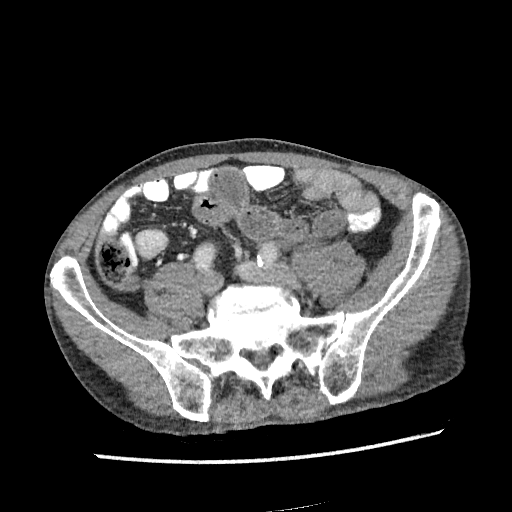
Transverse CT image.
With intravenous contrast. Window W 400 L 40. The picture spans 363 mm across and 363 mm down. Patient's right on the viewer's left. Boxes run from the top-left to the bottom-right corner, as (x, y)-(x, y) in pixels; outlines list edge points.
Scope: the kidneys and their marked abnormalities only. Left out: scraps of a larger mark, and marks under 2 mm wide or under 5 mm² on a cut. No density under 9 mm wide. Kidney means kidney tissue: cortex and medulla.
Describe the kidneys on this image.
No kidney is on this slice, which lies about 4 cm below the level of the kidneys.